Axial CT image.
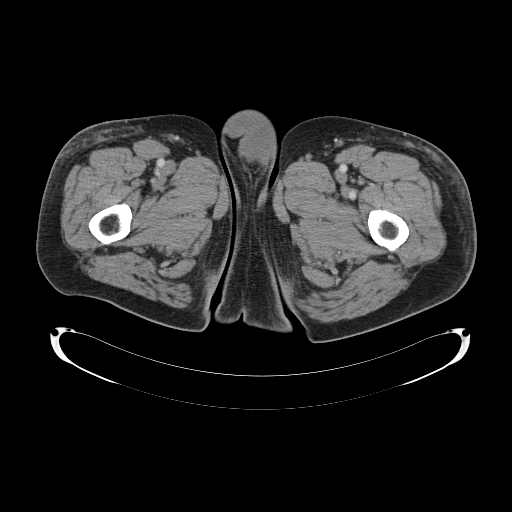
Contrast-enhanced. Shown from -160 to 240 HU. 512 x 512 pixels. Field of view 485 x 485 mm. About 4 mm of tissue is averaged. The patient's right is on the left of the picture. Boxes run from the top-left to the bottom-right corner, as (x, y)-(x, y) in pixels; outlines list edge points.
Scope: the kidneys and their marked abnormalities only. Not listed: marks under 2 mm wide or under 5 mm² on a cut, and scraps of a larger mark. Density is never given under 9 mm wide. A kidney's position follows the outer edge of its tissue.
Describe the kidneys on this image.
The slice lies below the level of the kidneys, by about 25 cm; no kidney tissue is cut.